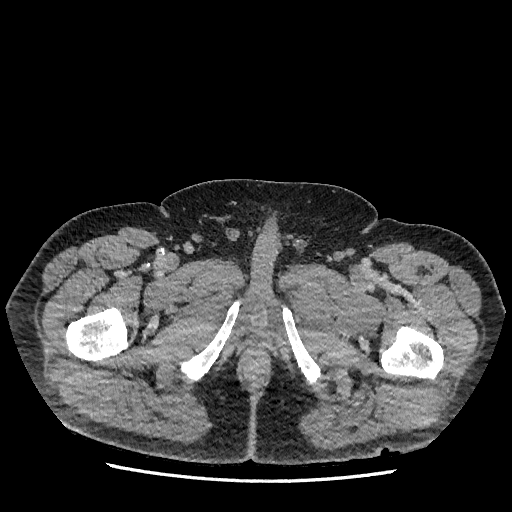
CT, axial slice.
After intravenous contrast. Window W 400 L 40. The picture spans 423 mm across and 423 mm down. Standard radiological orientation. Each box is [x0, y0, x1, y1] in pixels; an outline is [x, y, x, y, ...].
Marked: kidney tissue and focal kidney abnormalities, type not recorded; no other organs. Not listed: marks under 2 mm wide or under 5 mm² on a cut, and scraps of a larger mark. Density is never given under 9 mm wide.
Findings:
The slice lies below the level of the kidneys, by about 20 cm; no kidney tissue is cut.